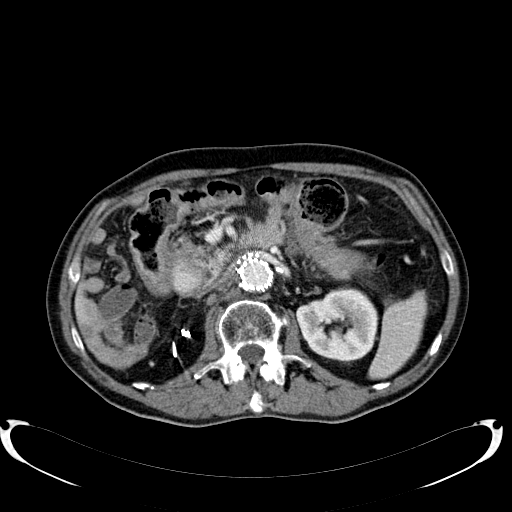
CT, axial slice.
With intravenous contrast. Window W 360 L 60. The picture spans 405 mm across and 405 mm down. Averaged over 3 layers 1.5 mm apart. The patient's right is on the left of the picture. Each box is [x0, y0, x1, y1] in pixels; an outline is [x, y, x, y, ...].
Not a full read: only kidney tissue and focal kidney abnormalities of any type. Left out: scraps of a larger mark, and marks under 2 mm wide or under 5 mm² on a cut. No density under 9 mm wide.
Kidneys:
The right renal fossa holds no kidney. Left kidney [294, 288, 379, 364].